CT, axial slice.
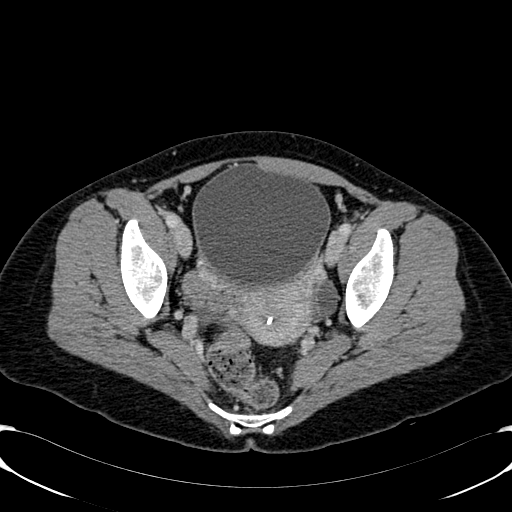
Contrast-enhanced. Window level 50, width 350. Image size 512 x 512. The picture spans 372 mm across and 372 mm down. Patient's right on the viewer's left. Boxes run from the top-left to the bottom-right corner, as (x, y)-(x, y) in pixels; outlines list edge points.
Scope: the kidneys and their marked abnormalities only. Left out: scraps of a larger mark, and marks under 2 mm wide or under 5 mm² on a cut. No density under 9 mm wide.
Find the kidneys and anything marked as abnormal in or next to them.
No kidney is on this slice, which lies roughly 12 cm below the level of the kidneys.